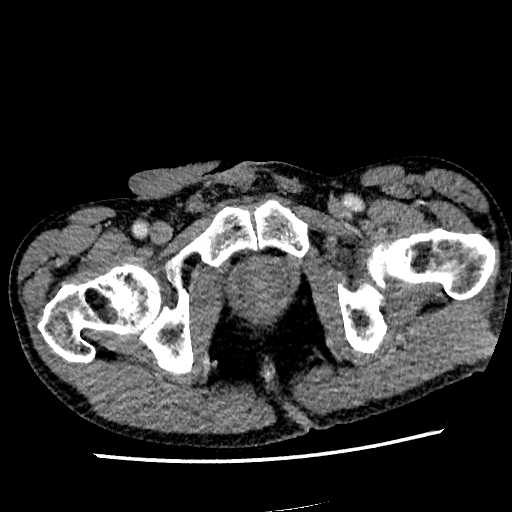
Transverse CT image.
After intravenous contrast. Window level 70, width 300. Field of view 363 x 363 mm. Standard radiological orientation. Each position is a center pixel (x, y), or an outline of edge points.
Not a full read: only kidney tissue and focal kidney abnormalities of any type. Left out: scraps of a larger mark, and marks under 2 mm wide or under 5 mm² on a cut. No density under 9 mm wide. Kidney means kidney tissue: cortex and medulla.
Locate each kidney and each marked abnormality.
No kidney is on this slice, which lies about 17 cm below the level of the kidneys.